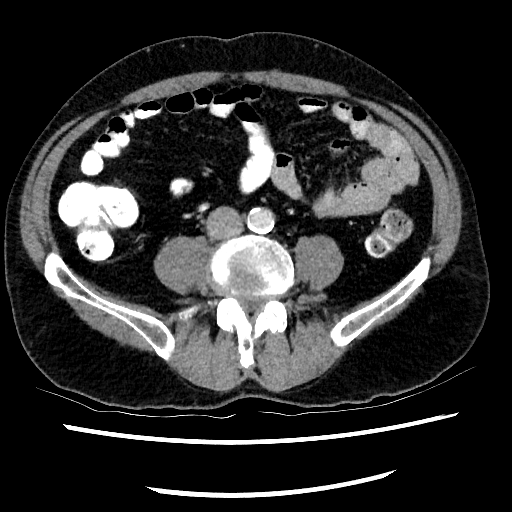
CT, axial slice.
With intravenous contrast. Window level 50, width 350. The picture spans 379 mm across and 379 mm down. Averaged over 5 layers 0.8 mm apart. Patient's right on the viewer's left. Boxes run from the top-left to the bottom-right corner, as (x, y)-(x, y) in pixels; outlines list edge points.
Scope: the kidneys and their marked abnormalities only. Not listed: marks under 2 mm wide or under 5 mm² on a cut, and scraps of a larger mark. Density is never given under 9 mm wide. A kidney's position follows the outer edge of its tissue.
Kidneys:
The slice lies below the level of the kidneys, by roughly 4 cm; no kidney tissue is cut.